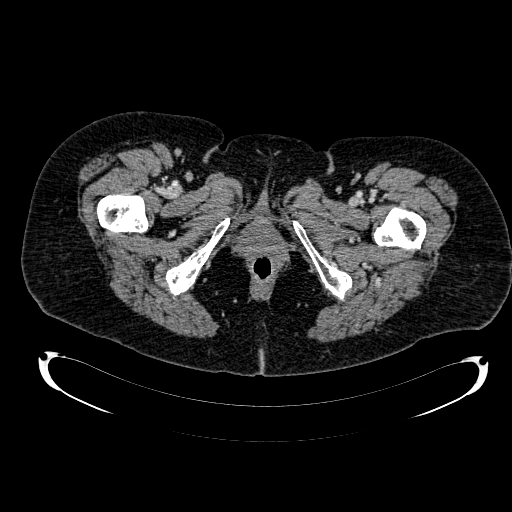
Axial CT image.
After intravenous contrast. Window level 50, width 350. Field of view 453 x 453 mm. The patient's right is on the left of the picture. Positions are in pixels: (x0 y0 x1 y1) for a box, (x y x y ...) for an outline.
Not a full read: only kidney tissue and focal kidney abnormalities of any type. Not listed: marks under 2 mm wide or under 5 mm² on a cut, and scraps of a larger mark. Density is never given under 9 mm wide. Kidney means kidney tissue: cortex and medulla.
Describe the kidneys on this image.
This slice is about 21 cm below the level of the kidneys and shows no kidney.